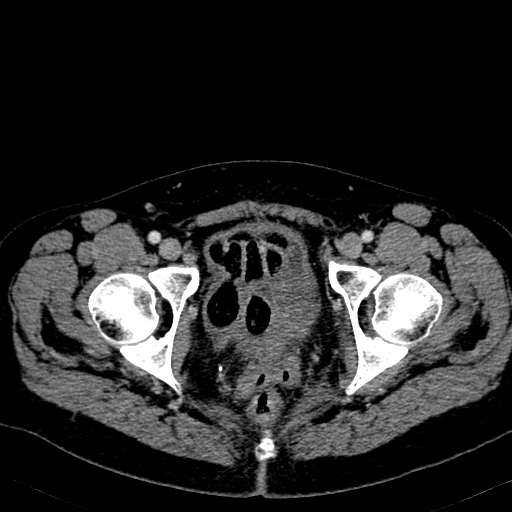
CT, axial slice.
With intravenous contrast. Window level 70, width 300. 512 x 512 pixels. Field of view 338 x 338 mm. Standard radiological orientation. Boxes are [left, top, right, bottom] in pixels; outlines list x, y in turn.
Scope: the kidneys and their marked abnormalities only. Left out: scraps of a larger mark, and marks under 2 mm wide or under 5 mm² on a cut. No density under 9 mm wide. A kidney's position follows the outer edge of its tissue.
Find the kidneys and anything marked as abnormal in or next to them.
This slice is about 16 cm below the level of the kidneys and shows no kidney.